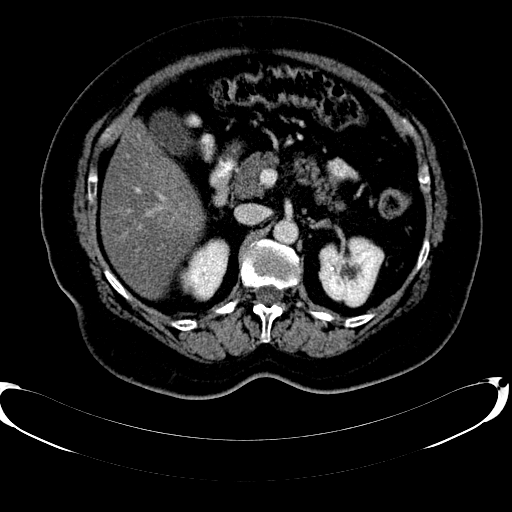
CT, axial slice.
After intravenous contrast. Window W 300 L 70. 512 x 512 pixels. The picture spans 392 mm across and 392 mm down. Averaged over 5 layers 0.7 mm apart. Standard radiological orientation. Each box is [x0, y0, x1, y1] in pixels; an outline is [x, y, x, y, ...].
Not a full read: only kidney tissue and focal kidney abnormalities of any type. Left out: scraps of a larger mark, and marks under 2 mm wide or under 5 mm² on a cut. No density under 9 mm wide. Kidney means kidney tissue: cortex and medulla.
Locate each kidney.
The right renal parenchyma is at [180, 239, 231, 302]; the slice crosses its upper pole. The left renal parenchyma is at [318, 237, 386, 309].
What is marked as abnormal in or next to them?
No lesion is recorded in either kidney on this cut.